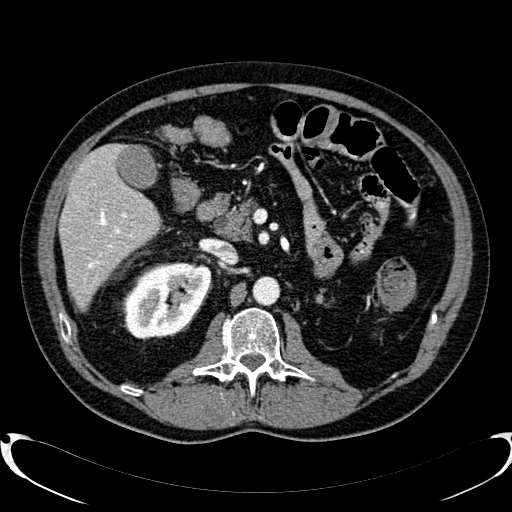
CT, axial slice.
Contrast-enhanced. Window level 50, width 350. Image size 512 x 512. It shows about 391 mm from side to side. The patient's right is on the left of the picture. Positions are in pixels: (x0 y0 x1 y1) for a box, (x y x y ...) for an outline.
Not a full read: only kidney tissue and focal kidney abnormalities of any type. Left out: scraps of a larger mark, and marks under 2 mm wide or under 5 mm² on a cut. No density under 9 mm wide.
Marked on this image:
Right kidney tissue: outline (174 264 189 264 195 267 207 267 210 270 211 285 208 289 207 295 204 298 202 305 196 311 194 317 187 324 187 326 184 327 182 330 178 331 177 333 161 337 136 338 128 330 127 327 126 300 128 295 134 290 137 282 145 274 155 270 156 268 171 266), cut through its upper third. There is no left kidney.